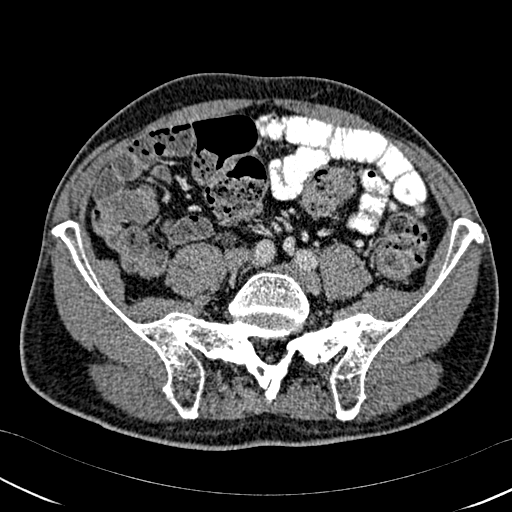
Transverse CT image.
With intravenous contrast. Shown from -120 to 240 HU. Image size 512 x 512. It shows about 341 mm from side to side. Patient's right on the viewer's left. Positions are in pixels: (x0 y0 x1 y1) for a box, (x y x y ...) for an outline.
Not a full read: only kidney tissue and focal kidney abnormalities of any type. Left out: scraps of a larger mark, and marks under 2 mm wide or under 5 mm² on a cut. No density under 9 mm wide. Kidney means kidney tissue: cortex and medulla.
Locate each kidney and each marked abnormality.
This slice is about 7 cm below the level of the kidneys and shows no kidney.